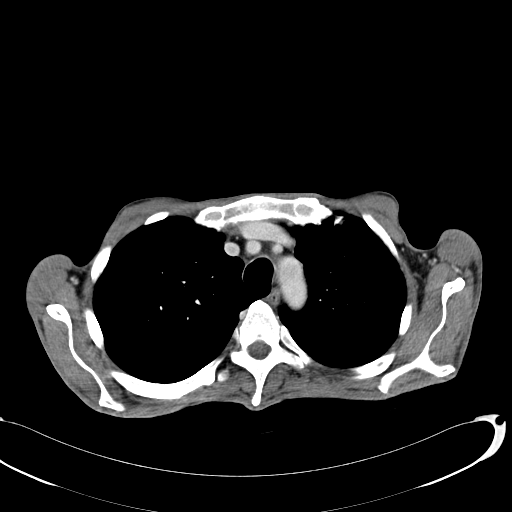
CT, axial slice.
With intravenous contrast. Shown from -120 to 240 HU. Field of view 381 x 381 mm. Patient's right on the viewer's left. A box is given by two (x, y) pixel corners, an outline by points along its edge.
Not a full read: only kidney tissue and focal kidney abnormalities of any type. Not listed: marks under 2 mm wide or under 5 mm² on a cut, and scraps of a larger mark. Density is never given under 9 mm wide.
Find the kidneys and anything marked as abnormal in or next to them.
No kidney is on this slice, which lies about 27 cm above the level of the kidney.